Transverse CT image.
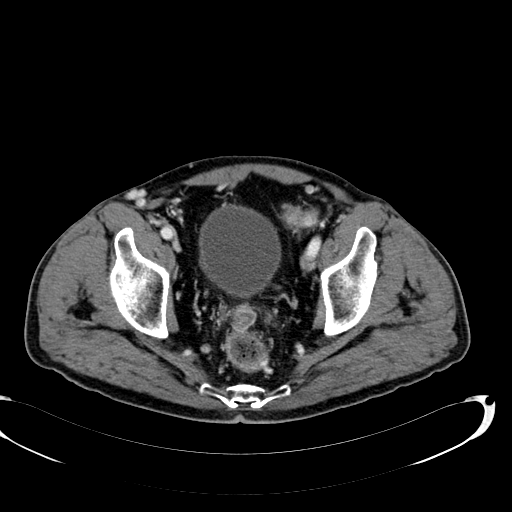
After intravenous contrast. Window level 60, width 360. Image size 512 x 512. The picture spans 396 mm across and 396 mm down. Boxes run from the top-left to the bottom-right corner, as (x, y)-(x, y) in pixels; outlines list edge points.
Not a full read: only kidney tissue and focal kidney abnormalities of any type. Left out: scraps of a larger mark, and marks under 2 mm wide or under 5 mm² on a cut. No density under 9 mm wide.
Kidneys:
This slice is roughly 13 cm below the level of the kidney and shows no kidney.